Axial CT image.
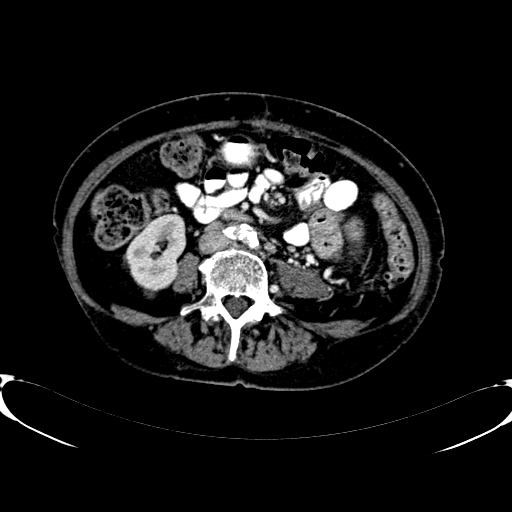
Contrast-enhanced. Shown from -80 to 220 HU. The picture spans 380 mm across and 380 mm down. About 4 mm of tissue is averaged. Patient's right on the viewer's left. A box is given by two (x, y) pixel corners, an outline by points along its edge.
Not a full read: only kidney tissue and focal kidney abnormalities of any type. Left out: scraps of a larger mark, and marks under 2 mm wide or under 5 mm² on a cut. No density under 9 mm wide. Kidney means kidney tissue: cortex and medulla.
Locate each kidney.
The right renal parenchyma is at (122, 212)-(188, 294). The left kidney is absent.
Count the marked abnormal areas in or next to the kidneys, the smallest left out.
One.
10 x 7 mm focal abnormality of the right kidney, posterior part, at (142, 287)-(158, 299).